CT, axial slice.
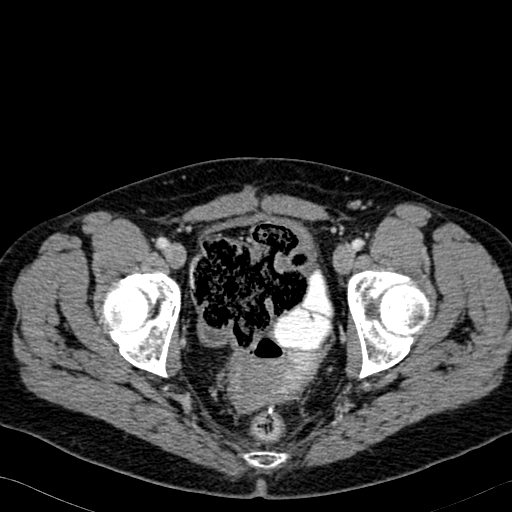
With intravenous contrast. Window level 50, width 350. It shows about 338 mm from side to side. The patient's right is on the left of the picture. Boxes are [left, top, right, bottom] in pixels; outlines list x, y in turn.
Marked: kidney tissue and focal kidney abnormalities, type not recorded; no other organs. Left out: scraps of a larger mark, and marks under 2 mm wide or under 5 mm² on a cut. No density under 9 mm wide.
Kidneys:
The slice lies below the level of the kidneys, by roughly 15 cm; no kidney tissue is cut.